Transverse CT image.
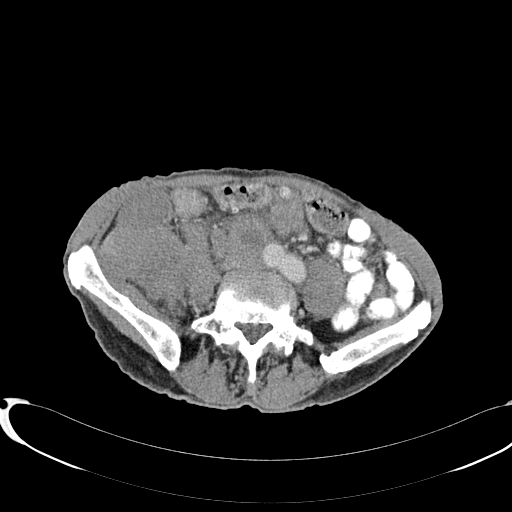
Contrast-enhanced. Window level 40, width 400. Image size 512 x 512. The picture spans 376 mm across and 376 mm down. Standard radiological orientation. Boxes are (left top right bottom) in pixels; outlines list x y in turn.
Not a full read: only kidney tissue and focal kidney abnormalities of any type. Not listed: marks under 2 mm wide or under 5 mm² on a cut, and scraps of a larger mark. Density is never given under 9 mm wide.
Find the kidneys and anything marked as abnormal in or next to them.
The slice lies below the level of the kidneys, by roughly 5 cm; no kidney tissue is cut.